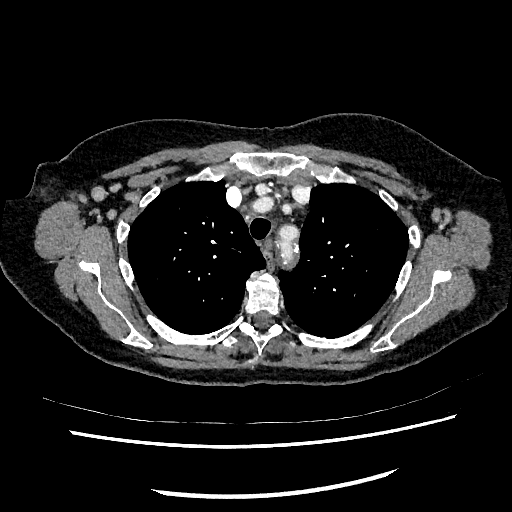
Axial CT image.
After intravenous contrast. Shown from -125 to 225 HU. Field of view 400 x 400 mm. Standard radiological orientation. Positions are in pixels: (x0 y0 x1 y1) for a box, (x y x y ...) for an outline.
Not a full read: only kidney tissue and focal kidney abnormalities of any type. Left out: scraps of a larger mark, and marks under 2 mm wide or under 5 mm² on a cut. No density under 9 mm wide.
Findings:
The slice lies above the level of the kidneys, by about 19 cm; no kidney tissue is cut.